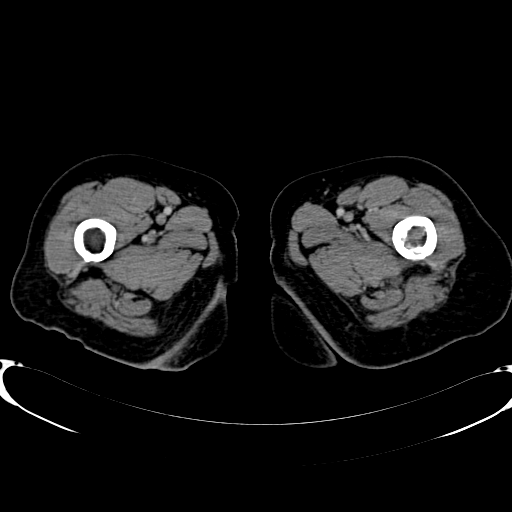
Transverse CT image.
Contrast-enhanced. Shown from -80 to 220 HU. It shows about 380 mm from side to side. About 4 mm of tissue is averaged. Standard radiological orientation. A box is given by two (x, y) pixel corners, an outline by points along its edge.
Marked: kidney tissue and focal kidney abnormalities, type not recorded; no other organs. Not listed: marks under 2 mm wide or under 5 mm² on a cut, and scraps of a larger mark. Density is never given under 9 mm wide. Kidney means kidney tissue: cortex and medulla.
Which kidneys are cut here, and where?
No kidney is on this slice, which lies about 24 cm below the level of the kidneys.
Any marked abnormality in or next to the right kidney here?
No.
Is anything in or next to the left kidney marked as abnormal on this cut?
No.